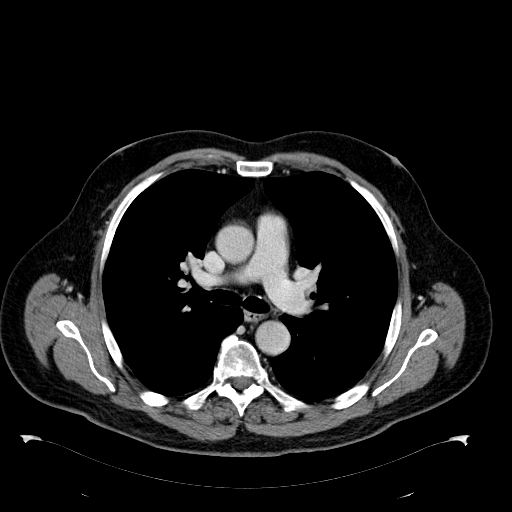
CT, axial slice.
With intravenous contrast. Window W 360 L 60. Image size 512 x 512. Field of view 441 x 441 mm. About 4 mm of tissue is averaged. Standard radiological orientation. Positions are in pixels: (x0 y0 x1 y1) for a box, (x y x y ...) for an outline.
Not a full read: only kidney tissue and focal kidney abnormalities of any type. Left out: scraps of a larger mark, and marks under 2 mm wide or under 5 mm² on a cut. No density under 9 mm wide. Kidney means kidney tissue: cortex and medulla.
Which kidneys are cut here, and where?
This slice is about 13 cm above the level of the kidneys and shows no kidney.
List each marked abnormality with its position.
None.